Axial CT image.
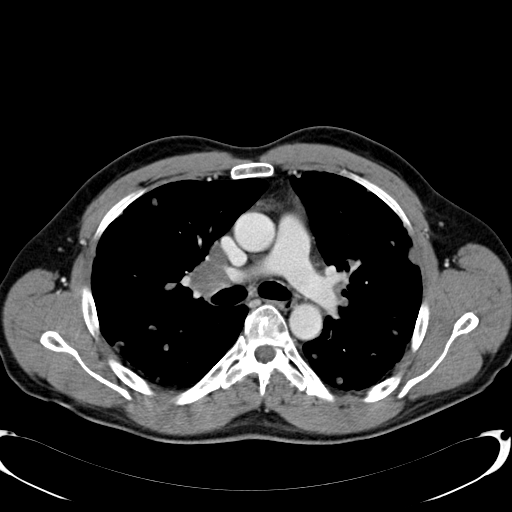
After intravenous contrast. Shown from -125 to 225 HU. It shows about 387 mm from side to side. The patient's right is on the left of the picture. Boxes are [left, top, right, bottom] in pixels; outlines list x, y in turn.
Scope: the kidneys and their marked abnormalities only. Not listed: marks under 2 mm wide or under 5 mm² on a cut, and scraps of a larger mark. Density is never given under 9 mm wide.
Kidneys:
The slice lies above the level of the kidney, by about 15 cm; no kidney tissue is cut.